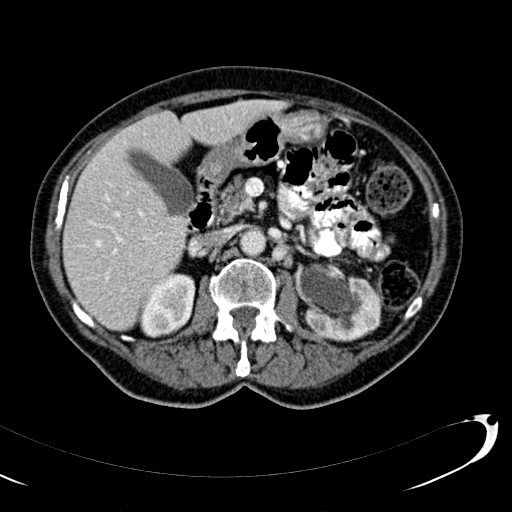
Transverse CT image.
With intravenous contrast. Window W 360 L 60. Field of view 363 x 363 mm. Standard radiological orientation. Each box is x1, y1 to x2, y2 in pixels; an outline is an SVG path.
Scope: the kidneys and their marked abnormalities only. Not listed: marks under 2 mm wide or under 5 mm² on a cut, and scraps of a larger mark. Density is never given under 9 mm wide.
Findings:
Right kidney tissue: outline M175 275L188 276L192 279L195 285V296L192 307V313L190 315L188 322L184 324L181 329L173 331L171 334H166L165 336L158 337L148 336L147 334H145L144 328L142 327V315L144 314V307L147 304L148 299L150 298L151 293L154 291V289L162 282H164L166 279L171 278Z, at the level of its upper third. Left kidney tissue: outline M348 278L365 279L371 285V287L378 293L379 297L381 298V322L379 323V326L377 329L372 331L371 333L366 334L360 339L351 341L324 339L323 337L317 336L315 332L307 326L305 320V313L307 310L315 307L317 311L322 313L323 315L329 316L332 319L343 320L345 323H349L350 317L361 308V303L358 302V300L348 291Z, cut through its middle third.
No abnormality is recorded in either kidney on this cut.